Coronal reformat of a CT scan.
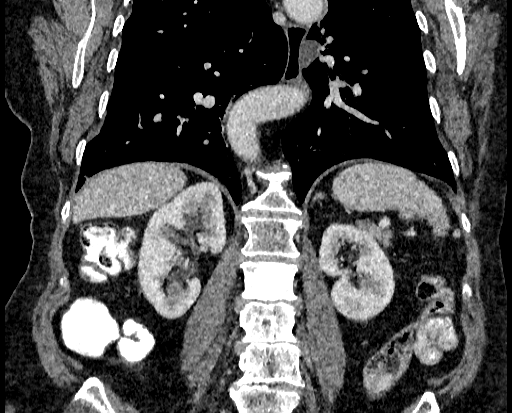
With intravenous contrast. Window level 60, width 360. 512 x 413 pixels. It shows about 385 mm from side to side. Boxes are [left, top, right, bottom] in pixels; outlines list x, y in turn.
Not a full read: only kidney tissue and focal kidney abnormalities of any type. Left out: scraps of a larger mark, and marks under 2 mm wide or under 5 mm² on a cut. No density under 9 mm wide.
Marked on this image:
Right kidney tissue: [136, 180, 228, 321]. The left renal parenchyma is at [317, 222, 396, 323].
No focal abnormality is marked in either kidney on this image.